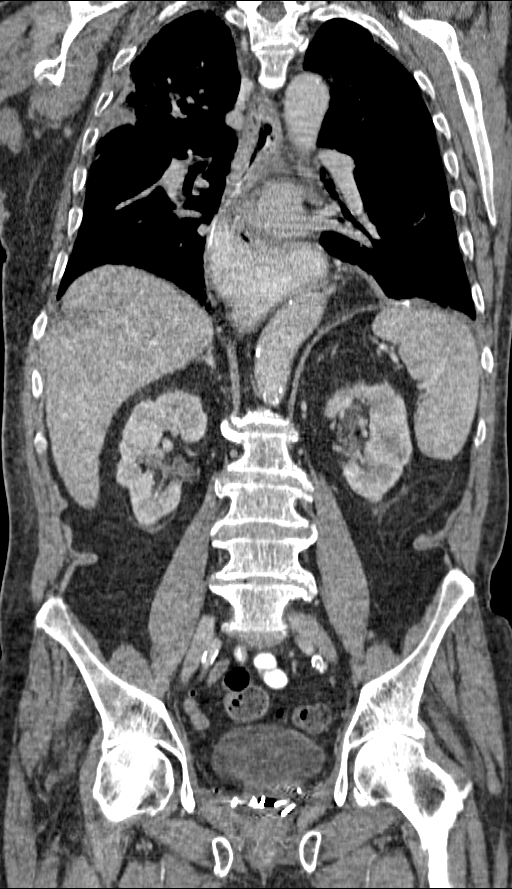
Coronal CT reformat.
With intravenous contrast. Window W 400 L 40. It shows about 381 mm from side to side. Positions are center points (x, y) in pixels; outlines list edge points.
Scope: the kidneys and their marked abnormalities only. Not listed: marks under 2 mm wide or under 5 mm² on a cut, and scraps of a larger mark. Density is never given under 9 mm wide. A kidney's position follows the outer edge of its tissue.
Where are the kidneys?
Right kidney tissue: outline (166, 391) (184, 391) (186, 393) (190, 393) (195, 397) (198, 397) (206, 413) (207, 425) (199, 441) (185, 441) (180, 437) (179, 431) (172, 423) (165, 423) (163, 425) (164, 429) (162, 431) (162, 437) (158, 443) (156, 462) (153, 467) (155, 470) (155, 485) (152, 489) (152, 492) (154, 494) (160, 494) (168, 484) (179, 480) (182, 484) (180, 489) (179, 503) (170, 514) (166, 516) (160, 516) (155, 524) (140, 524) (134, 514) (131, 497) (128, 491) (122, 487) (122, 485) (117, 479) (116, 470) (121, 458) (119, 448) (129, 414) (140, 403) (144, 403) (146, 401) (154, 401). Left kidney tissue: outline (358, 383) (368, 383) (369, 385) (385, 385) (397, 391) (404, 398) (404, 404) (406, 407) (406, 418) (411, 433) (411, 460) (404, 469) (397, 482) (390, 490) (383, 495) (382, 499) (378, 502) (372, 502) (362, 496) (359, 496) (351, 488) (343, 474) (346, 462) (350, 464) (356, 464) (362, 468) (365, 468) (368, 465) (363, 463) (365, 458) (366, 442) (369, 440) (369, 421) (371, 418) (367, 404) (360, 397) (355, 397) (352, 400) (352, 403) (344, 407) (333, 419) (326, 417) (324, 413) (325, 404) (337, 393) (344, 389) (350, 389) (357, 385).
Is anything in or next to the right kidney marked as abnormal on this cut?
No. The right kidney shows no marked focal lesion here.
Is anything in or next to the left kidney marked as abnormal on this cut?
None to list on this cut.